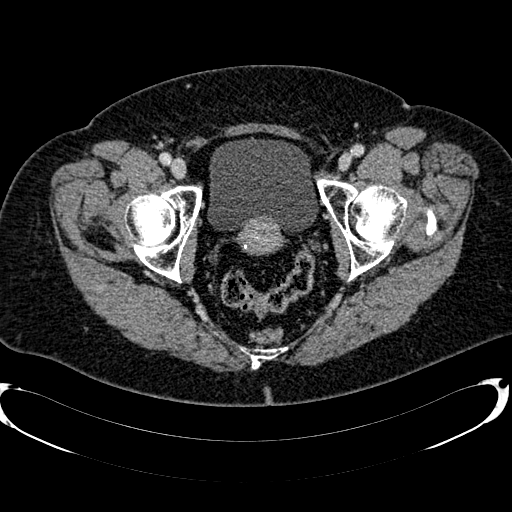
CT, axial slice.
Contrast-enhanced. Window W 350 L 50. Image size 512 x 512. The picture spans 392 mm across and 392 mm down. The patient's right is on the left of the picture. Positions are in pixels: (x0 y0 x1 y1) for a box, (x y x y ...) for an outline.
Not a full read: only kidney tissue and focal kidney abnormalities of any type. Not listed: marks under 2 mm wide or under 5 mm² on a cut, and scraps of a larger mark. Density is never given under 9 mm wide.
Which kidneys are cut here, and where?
The slice lies below the level of the kidneys, by about 15 cm; no kidney tissue is cut.
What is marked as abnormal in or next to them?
None.